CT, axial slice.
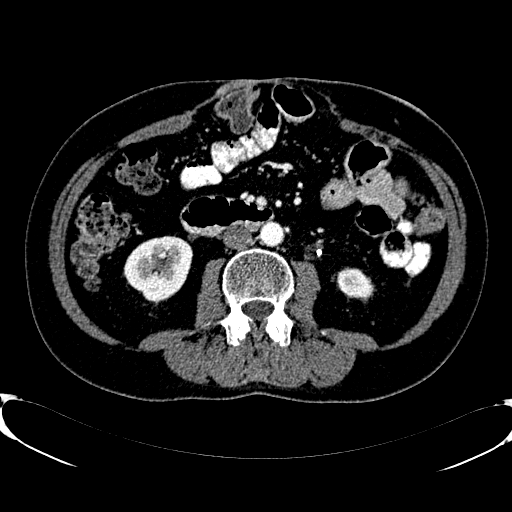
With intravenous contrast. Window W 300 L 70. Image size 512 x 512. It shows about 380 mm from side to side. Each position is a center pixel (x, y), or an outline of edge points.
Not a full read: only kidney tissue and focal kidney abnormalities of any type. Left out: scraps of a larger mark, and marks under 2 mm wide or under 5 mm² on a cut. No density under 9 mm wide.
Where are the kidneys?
Right kidney tissue: outline (166, 236) (181, 238) (183, 241) (190, 245) (193, 255) (189, 272) (187, 273) (185, 282) (183, 283) (181, 288) (174, 295) (169, 296) (164, 300) (160, 300) (159, 302) (154, 302) (153, 300) (147, 299) (142, 292) (136, 290) (128, 283) (127, 277) (125, 276) (125, 264) (127, 263) (127, 260) (129, 256) (132, 254) (132, 252) (141, 244) (154, 238), cut through its lower third. Left kidney tissue: outline (345, 268) (356, 268) (359, 271) (361, 271) (367, 278) (371, 280) (372, 285) (375, 288) (373, 294) (371, 296) (369, 296) (368, 298) (354, 298) (353, 296) (346, 295) (341, 290) (340, 285) (338, 284) (338, 274) (340, 273) (342, 269); the slice crosses its lower third.
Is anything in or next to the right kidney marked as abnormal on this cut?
No. The right kidney shows no marked focal abnormality here.
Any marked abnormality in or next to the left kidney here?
No. No focal abnormality is recorded in the left kidney on this cut.